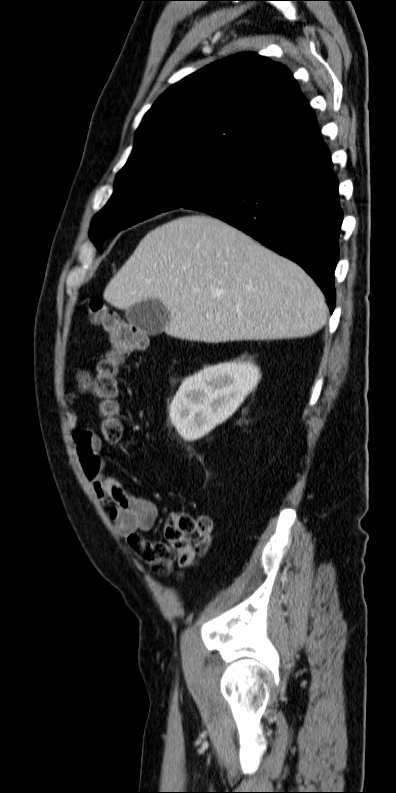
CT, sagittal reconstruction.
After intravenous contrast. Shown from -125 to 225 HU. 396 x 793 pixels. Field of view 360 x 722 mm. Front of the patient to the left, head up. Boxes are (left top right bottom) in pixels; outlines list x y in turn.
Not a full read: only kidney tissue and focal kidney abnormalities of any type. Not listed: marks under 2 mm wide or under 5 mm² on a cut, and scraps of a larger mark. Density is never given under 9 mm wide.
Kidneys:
The right renal parenchyma is at (167 359 263 443).
The right kidney shows no marked focal abnormality here.